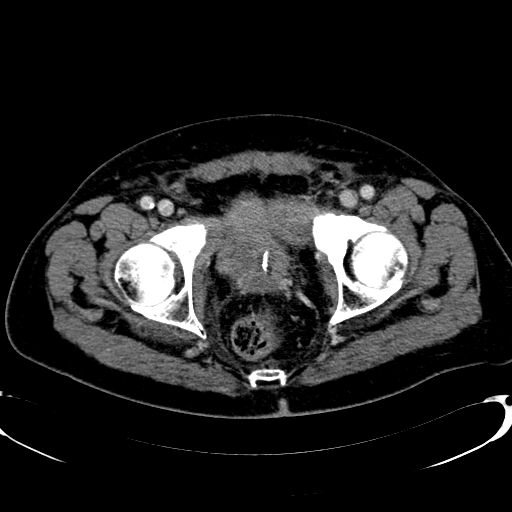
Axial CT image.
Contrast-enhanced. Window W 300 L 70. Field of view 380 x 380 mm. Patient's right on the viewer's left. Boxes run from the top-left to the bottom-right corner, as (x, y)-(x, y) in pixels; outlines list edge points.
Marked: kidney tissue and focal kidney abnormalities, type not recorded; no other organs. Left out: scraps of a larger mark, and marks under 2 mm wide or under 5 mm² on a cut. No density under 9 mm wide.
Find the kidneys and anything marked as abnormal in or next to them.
The slice lies below the level of the kidneys, by roughly 17 cm; no kidney tissue is cut.